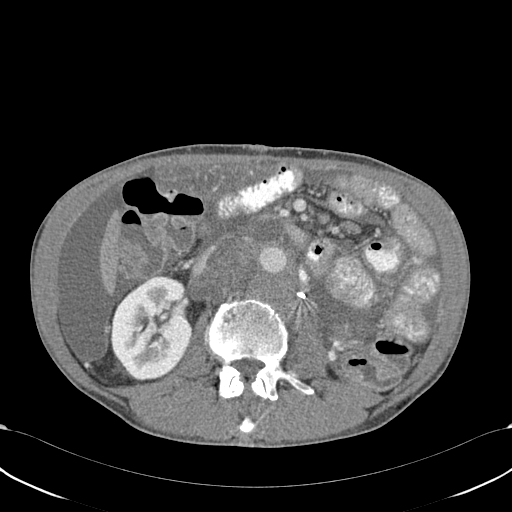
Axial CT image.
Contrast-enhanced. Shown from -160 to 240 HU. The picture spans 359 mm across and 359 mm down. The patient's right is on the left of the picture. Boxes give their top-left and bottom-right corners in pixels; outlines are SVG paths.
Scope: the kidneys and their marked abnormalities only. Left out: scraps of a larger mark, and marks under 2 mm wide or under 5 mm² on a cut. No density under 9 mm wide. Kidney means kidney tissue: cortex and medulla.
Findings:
Right kidney x1=110 y1=275 x2=193 y2=381, at the level of its interpolar region. There is no left kidney.
The right kidney shows no marked focal lesion here.